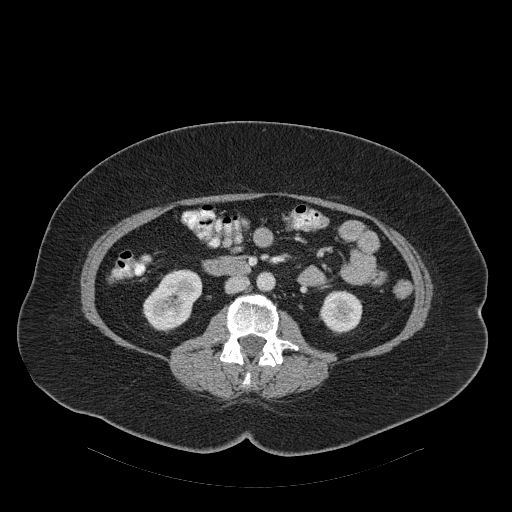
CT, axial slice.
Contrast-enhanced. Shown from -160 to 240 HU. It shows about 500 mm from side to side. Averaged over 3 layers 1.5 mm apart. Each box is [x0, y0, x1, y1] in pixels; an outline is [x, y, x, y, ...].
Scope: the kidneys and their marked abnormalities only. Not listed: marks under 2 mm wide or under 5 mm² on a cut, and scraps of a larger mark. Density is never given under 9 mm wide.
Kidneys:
Right kidney [143, 268, 204, 331], cut through its lower pole. Left kidney tissue: [319, 290, 364, 334], cut through its lower pole.
No focal abnormality is marked in either kidney on this image.